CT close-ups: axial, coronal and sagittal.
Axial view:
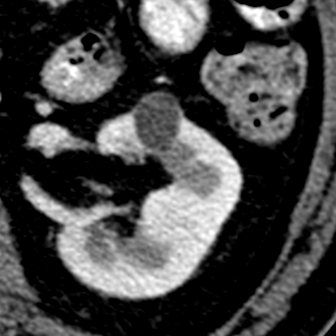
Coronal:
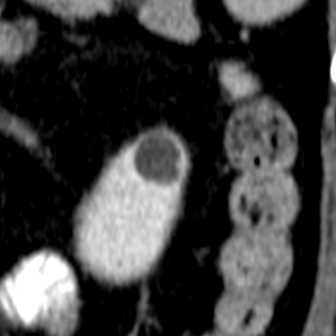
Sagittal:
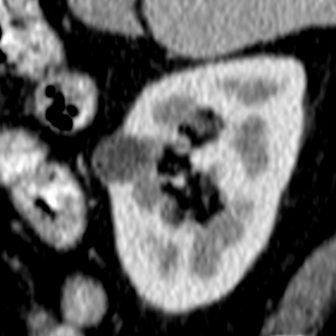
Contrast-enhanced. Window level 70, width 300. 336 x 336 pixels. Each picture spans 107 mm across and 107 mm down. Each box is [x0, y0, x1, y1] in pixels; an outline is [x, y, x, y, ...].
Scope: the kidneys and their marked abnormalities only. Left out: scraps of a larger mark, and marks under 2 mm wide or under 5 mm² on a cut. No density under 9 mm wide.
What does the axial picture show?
Left kidney tissue: outline [131, 112, 135, 113, 137, 120, 137, 131, 142, 141, 149, 148, 153, 150, 164, 148, 173, 139, 173, 134, 178, 127, 180, 117, 185, 116, 192, 124, 202, 127, 213, 136, 230, 153, 231, 158, 235, 160, 238, 168, 242, 172, 242, 188, 238, 203, 219, 233, 214, 247, 209, 250, 206, 258, 182, 284, 158, 296, 119, 296, 102, 291, 78, 279, 68, 271, 66, 265, 61, 260, 56, 243, 56, 235, 62, 229, 103, 229, 105, 231, 126, 234, 140, 220, 140, 217, 147, 210, 150, 200, 166, 184, 168, 180, 166, 169, 155, 158, 143, 157, 139, 160, 124, 160, 121, 155, 114, 155, 111, 150, 105, 150, 99, 140, 99, 134, 107, 124, 119, 117, 126, 117]; the slice crosses its interpolar region.
| Finding | Site and notes | Size | Density | Location |
|---|---|---|---|---|
| focal abnormality, left kidney | anterior part | 1.8 x 1.4 cm | average density 15 HU, near water density, darker than the nearby kidney tissue (about 105 HU) | [133, 91, 182, 152] |
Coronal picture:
Left kidney tissue: outline [140, 137, 142, 142, 137, 151, 136, 159, 147, 181, 157, 186, 169, 186, 179, 179, 178, 163, 181, 156, 173, 142, 174, 137, 183, 144, 187, 156, 188, 170, 186, 181, 175, 217, 162, 241, 158, 255, 139, 275, 132, 276, 125, 281, 111, 285, 94, 276, 83, 265, 78, 247, 80, 221, 83, 212, 94, 198, 96, 190, 110, 164, 123, 149].
| Finding | Site and notes | Size | Density | Location |
|---|---|---|---|---|
| focal abnormality, left kidney | - | 1.8 x 1.4 cm | - | [134, 132, 183, 189] |
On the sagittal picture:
Left kidney tissue: outline [263, 55, 287, 58, 296, 62, 300, 65, 304, 74, 303, 135, 290, 178, 282, 193, 277, 217, 273, 223, 267, 246, 253, 260, 252, 265, 239, 283, 231, 289, 229, 294, 225, 295, 216, 303, 203, 305, 188, 314, 166, 315, 144, 302, 137, 293, 132, 281, 125, 273, 115, 238, 112, 197, 108, 188, 110, 186, 125, 185, 150, 164, 150, 153, 139, 138, 134, 134, 122, 134, 121, 129, 131, 112, 136, 98, 142, 94, 146, 87, 160, 81, 167, 74, 186, 73, 208, 63, 229, 62].
| Finding | Site and notes | Size | Density | Location |
|---|---|---|---|---|
| focal abnormality, left kidney | anterior part | 1.9 x 1.7 cm | - | [90, 132, 152, 188] |
The focal abnormality at [133, 91, 182, 152] (axial), [134, 132, 183, 189] (coronal) and [90, 132, 152, 188] (sagittal) is one and the same: left kidney, anterior part, at the junction of the lower pole and interpolar region, 14 mm wide, 18 mm deep and 17 mm tall on these cuts.